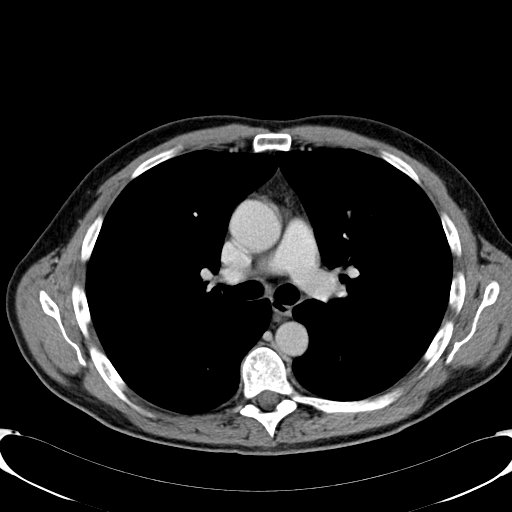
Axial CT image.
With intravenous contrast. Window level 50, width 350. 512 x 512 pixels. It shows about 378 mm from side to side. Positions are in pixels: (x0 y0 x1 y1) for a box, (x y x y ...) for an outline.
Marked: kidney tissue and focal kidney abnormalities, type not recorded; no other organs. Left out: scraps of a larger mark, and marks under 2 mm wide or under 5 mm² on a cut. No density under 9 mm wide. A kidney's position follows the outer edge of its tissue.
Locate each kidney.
The slice lies above the level of the kidney, by roughly 18 cm; no kidney tissue is cut.
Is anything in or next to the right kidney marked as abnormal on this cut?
No.
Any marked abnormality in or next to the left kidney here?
No.